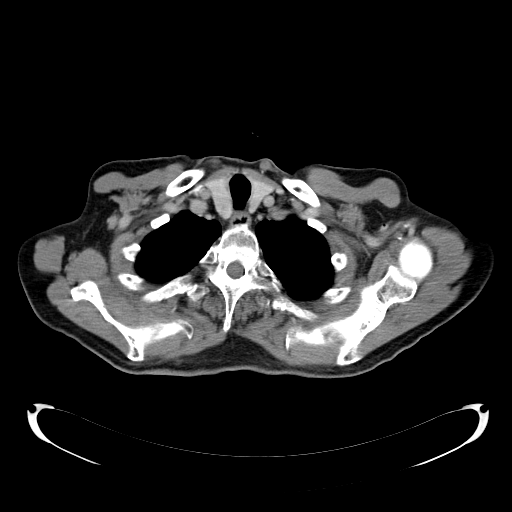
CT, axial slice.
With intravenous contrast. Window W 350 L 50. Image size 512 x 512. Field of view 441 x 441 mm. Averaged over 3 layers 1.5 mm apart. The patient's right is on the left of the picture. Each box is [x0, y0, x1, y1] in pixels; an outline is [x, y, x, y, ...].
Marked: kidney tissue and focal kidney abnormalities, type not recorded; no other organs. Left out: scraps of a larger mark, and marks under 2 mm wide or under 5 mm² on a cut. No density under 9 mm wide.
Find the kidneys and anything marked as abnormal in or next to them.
The slice lies above the level of the kidneys, by roughly 24 cm; no kidney tissue is cut.